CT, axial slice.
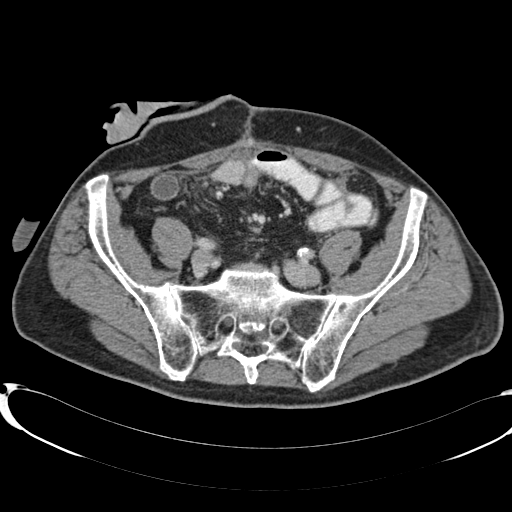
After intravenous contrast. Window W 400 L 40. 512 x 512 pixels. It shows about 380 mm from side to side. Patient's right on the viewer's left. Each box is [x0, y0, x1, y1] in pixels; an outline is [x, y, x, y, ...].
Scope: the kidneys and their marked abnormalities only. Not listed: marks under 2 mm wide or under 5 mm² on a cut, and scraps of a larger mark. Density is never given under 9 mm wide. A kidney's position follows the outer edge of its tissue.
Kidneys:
This slice is about 6 cm below the level of the kidney and shows no kidney.